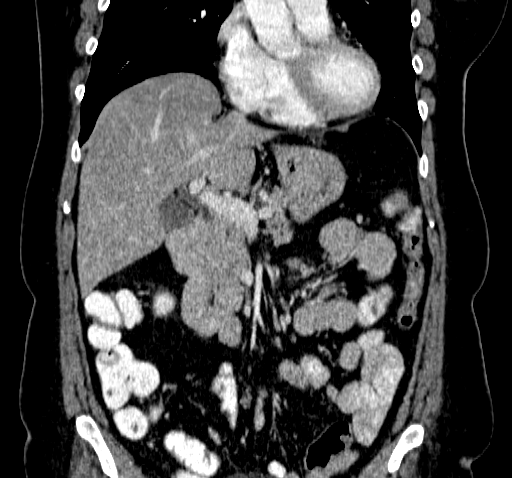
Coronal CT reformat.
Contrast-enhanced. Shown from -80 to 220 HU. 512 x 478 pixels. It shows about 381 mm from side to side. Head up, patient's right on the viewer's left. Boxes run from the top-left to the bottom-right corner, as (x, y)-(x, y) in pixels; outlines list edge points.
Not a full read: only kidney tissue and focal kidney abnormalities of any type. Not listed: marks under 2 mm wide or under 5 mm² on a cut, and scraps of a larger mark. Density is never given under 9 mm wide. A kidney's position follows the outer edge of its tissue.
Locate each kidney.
The right renal parenchyma is at (153, 292)-(176, 316). No left kidney on this image.
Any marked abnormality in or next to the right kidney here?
No. No focal abnormality is recorded in the right kidney on this cut.
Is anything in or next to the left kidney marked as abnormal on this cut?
No.